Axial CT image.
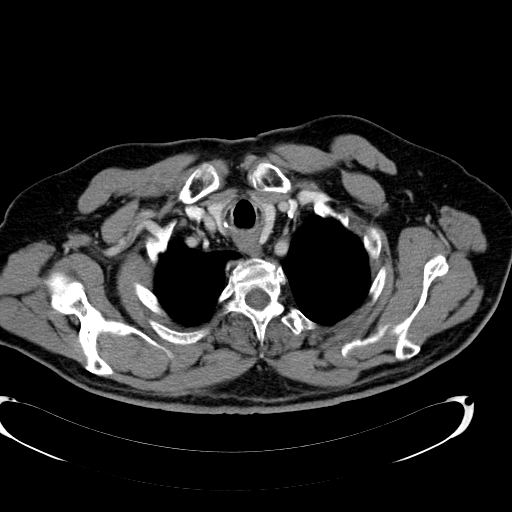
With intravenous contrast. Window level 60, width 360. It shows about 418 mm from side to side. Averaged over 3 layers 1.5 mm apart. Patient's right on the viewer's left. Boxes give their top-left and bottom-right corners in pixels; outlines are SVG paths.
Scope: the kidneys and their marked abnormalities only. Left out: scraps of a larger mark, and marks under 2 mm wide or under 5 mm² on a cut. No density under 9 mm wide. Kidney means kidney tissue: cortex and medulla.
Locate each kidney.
This slice is roughly 25 cm above the level of the kidneys and shows no kidney.
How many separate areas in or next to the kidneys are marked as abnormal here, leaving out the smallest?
None.